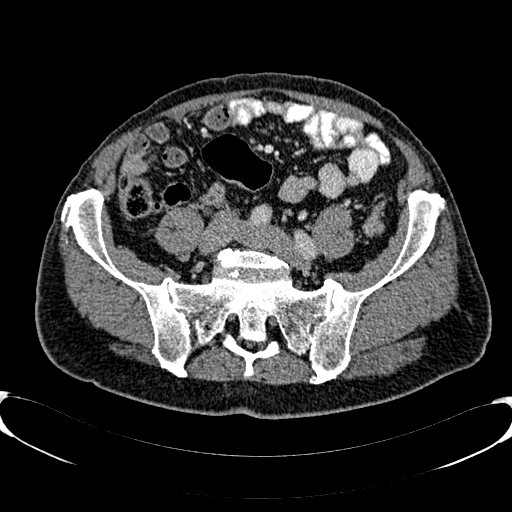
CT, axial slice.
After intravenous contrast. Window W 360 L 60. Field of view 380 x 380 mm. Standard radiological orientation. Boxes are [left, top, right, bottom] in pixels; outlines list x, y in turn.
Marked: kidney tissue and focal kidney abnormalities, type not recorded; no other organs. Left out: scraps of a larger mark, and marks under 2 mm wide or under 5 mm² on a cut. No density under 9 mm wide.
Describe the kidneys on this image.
No kidney is on this slice, which lies about 6 cm below the level of the kidneys.